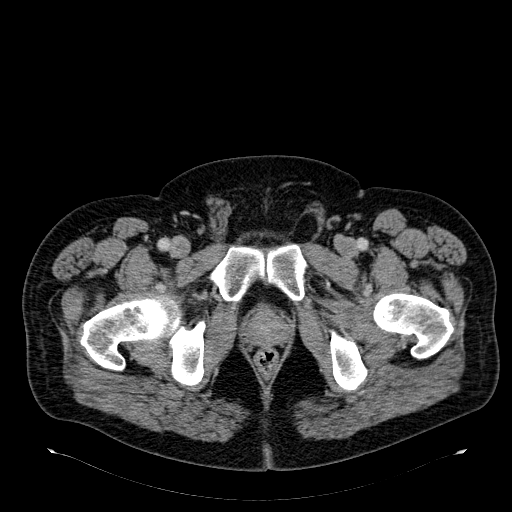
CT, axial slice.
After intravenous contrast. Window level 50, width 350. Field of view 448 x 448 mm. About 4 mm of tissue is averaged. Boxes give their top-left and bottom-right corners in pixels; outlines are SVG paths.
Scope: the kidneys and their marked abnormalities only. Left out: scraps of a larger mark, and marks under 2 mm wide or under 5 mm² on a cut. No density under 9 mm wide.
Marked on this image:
The slice lies below the level of the kidneys, by about 24 cm; no kidney tissue is cut.